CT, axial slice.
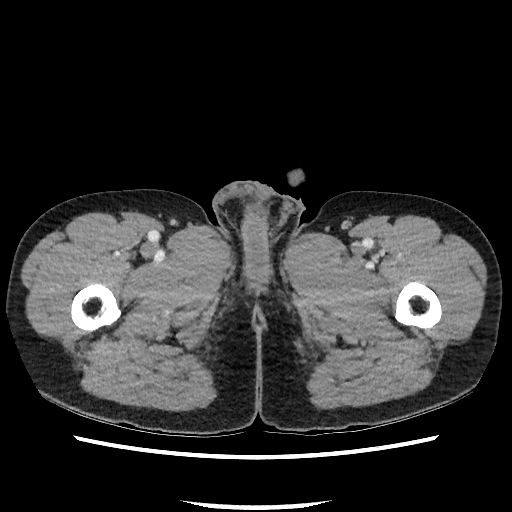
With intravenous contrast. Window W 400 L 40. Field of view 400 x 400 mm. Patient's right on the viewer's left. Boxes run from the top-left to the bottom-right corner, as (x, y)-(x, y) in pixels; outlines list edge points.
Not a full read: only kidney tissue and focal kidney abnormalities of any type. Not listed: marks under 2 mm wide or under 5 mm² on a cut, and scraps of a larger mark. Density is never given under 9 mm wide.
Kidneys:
This slice is roughly 27 cm below the level of the kidneys and shows no kidney.